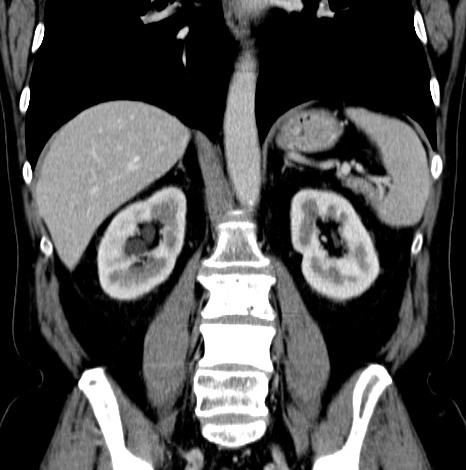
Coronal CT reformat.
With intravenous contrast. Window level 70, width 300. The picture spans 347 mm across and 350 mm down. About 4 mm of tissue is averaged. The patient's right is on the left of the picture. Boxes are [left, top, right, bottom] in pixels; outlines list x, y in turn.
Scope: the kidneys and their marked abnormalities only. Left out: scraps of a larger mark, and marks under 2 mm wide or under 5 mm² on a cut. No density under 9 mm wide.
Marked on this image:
Right kidney tissue: outline [169, 187, 179, 188, 184, 194, 186, 200, 185, 241, 176, 259, 173, 270, 164, 282, 141, 298, 134, 300, 119, 300, 112, 298, 103, 289, 100, 284, 99, 278, 98, 253, 99, 245, 103, 235, 116, 214, 131, 204, 145, 200, 156, 192]. Left kidney tissue: outline [303, 189, 314, 189, 317, 191, 332, 192, 343, 197, 351, 204, 360, 218, 362, 224, 365, 226, 365, 229, 372, 238, 373, 245, 377, 253, 380, 270, 377, 278, 363, 294, 355, 298, 351, 298, 341, 302, 320, 294, 307, 282, 302, 271, 302, 256, 294, 248, 291, 239, 291, 204, 294, 196].
No lesion is recorded in either kidney on this cut.